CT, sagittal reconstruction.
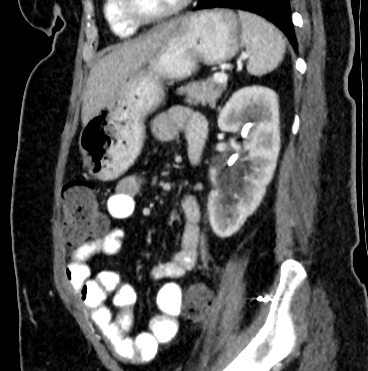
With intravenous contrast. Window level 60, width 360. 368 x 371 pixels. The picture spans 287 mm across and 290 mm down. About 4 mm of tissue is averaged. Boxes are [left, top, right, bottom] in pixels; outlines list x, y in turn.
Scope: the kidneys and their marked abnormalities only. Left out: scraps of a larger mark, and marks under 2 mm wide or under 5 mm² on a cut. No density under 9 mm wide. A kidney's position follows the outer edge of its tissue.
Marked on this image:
The left renal parenchyma is at [206, 83, 282, 240].
No focal lesion is recorded in the left kidney on this cut.